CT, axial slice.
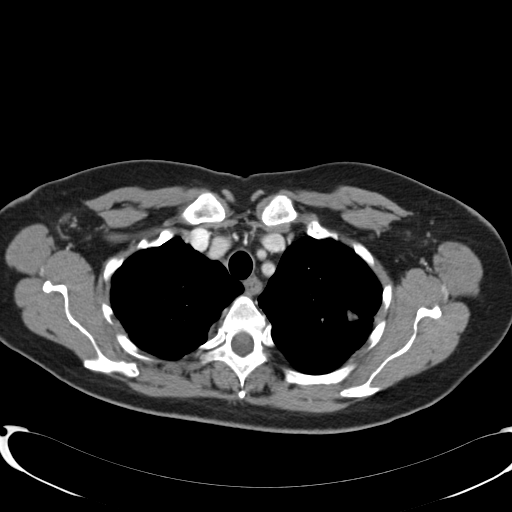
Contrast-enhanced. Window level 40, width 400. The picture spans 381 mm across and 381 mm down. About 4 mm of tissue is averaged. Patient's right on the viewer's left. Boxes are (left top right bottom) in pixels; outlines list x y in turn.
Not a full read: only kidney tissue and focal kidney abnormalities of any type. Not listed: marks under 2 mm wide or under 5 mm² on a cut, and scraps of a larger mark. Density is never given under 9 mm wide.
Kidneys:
This slice is roughly 21 cm above the level of the kidneys and shows no kidney.